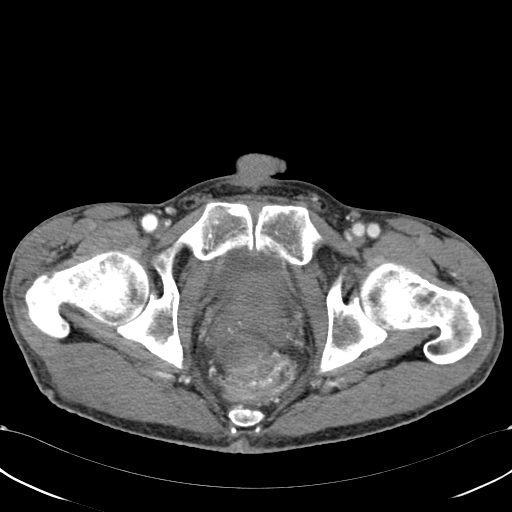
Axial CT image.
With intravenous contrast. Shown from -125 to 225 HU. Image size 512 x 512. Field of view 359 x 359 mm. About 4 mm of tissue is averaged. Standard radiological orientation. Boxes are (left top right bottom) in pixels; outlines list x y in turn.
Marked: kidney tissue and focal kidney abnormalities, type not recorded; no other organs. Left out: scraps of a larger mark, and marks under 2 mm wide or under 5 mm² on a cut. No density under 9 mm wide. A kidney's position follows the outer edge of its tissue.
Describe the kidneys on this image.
This slice is roughly 17 cm below the level of the kidney and shows no kidney.